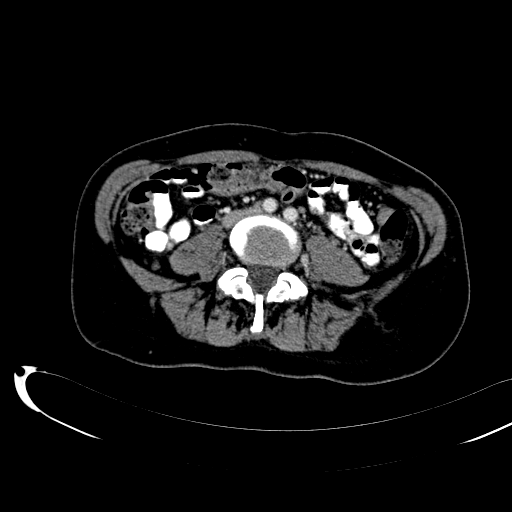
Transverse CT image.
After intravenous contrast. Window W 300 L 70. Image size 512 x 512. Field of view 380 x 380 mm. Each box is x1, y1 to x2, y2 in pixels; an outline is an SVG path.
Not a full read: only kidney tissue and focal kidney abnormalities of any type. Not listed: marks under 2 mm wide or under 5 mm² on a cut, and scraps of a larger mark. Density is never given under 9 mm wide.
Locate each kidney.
No kidney is on this slice, which lies about 3 cm below the level of the kidneys.
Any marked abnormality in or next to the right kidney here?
No.
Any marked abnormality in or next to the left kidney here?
No.